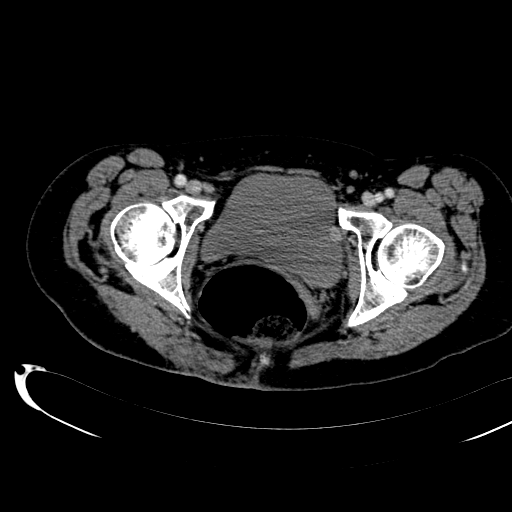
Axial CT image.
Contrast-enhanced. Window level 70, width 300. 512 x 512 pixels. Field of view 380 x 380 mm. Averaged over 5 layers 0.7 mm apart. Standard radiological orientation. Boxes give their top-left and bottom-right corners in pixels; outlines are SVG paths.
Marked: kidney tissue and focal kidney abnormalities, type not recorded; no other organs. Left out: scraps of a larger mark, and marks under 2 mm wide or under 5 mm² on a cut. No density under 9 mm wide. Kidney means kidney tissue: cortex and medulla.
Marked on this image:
No kidney is on this slice, which lies roughly 20 cm below the level of the kidneys.